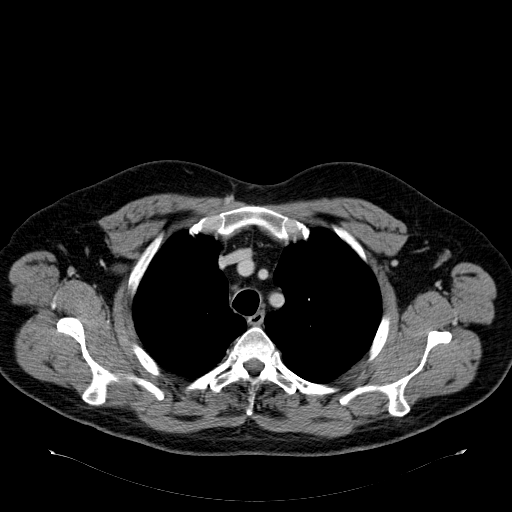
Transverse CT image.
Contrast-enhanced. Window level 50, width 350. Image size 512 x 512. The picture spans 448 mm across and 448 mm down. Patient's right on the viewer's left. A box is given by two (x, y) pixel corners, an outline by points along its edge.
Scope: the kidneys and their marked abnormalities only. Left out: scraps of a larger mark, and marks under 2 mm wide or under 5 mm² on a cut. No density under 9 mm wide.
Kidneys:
No kidney is on this slice, which lies roughly 24 cm above the level of the kidneys.